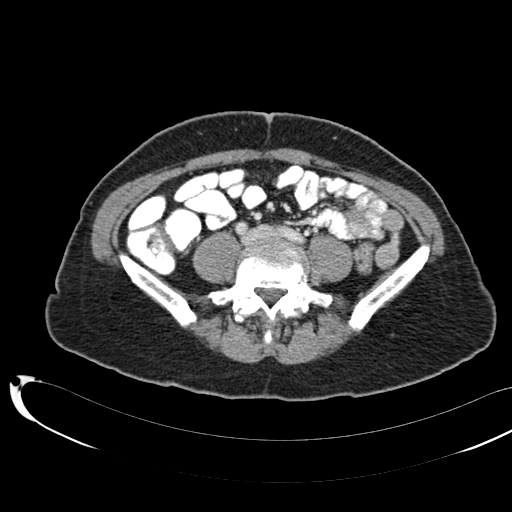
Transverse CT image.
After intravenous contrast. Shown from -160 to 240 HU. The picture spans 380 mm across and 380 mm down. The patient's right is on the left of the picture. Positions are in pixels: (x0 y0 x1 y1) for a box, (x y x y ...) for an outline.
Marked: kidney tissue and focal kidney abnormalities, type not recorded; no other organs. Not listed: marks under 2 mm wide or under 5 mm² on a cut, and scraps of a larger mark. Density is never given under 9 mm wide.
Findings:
The slice lies below the level of the kidneys, by about 3 cm; no kidney tissue is cut.